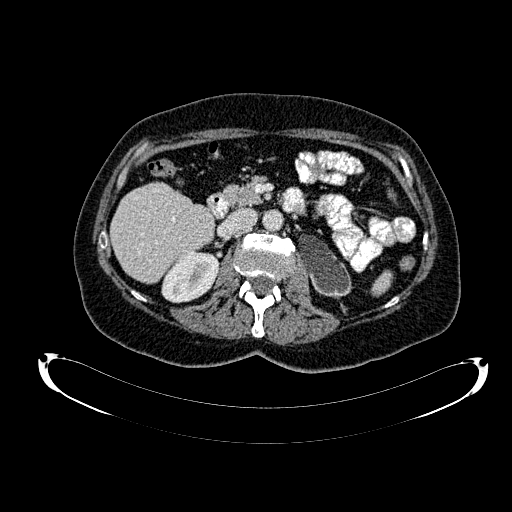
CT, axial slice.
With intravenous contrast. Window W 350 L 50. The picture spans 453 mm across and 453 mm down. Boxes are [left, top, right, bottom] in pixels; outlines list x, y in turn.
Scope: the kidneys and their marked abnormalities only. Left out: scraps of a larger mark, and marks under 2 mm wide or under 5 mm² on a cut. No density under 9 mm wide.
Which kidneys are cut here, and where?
Right kidney [161, 249, 221, 305], cut through its upper pole. The left renal parenchyma is at [308, 262, 354, 299], cut through its lower pole.
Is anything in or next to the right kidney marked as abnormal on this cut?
No. No focal abnormality is marked in the right kidney on this image.
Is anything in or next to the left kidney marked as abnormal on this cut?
No. No abnormality is recorded in the left kidney on this cut.